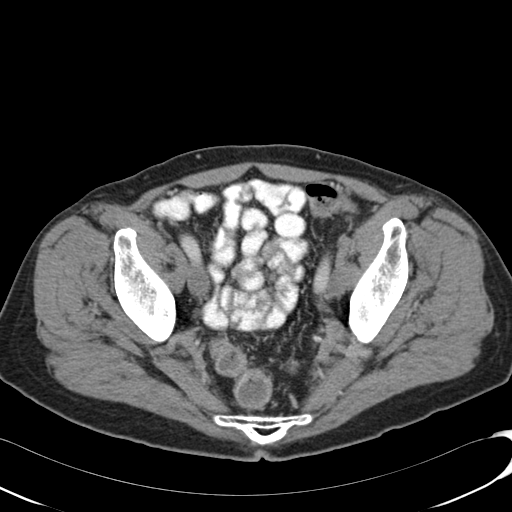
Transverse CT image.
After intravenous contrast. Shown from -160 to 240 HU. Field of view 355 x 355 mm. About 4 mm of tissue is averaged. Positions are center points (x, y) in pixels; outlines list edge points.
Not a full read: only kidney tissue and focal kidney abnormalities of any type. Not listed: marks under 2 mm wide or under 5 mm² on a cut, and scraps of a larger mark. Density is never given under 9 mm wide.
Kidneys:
The slice lies below the level of the kidneys, by roughly 12 cm; no kidney tissue is cut.